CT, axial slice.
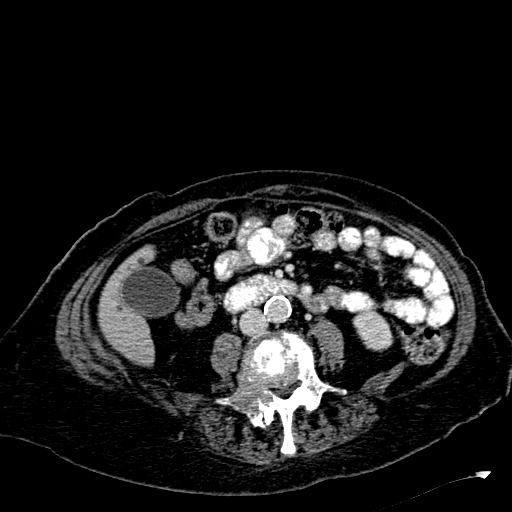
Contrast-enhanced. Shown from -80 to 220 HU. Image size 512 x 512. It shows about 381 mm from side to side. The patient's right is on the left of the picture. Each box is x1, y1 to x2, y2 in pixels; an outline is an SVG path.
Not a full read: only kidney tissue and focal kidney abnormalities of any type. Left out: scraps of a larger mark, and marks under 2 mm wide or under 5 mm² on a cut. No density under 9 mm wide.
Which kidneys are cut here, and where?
The right kidney ends at about this level. The left renal parenchyma is at x1=351 y1=309 x2=394 y2=352, at the level of its lower third.
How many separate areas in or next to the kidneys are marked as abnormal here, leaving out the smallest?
None.
The left kidney shows no marked lesion here.